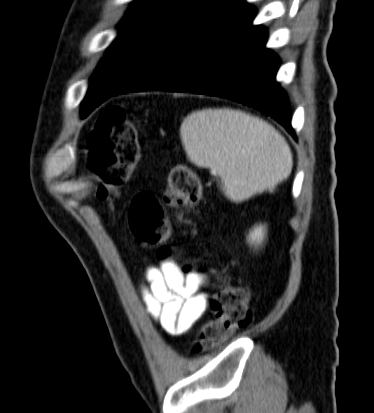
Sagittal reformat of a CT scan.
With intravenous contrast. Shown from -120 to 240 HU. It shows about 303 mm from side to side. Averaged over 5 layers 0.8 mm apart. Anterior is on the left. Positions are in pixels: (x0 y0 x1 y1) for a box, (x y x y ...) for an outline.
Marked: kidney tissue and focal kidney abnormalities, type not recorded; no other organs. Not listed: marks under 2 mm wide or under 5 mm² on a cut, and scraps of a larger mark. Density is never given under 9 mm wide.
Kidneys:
Left kidney tissue: outline (256 226 265 226 266 228 265 242 259 248 254 248 251 246 249 240 247 238 251 230).
The left kidney shows no marked lesion here.